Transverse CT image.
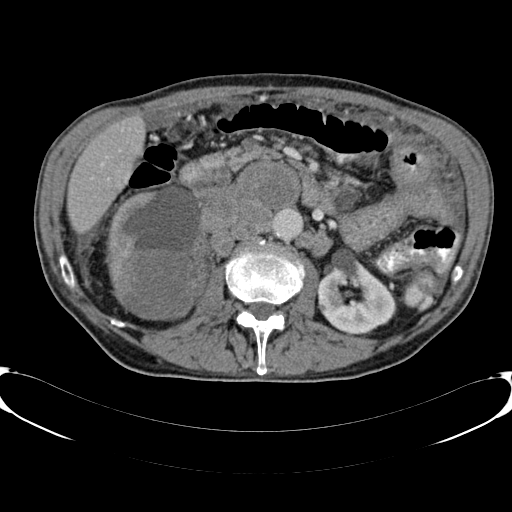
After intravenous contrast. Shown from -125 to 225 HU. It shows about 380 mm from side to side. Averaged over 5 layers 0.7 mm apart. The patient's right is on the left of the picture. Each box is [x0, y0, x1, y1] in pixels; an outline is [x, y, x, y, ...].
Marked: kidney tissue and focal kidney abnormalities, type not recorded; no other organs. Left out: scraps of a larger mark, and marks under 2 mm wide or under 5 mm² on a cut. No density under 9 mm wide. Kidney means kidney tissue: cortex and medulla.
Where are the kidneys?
Right kidney tissue: outline [138, 194, 154, 194, 154, 198, 152, 199, 150, 204, 135, 217, 133, 217, 125, 225, 124, 228, 125, 233, 131, 239, 133, 244, 141, 250, 135, 253, 125, 265, 123, 271, 122, 300, 115, 290, 109, 268, 109, 226, 117, 209, 127, 199]. Left kidney tissue: outline [355, 259, 367, 271, 369, 271, 383, 283, 390, 292, 395, 303, 395, 312, 386, 324, 380, 326, 369, 333, 364, 334, 346, 333, 335, 328, 324, 317, 322, 312, 325, 309, 324, 307, 322, 305, 319, 305, 318, 301, 318, 290, 322, 280, 334, 270, 334, 267, 342, 270, 345, 275, 353, 275, 356, 272].
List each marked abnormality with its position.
- Abnormality of the right kidney, 66 by 58 mm, outline [138, 251, 175, 251, 181, 253, 195, 253, 203, 259, 205, 263, 205, 282, 202, 291, 191, 309, 178, 320, 153, 320, 141, 318, 133, 312, 131, 312, 123, 301, 123, 270, 126, 262, 131, 258, 134, 253]; mean about 30 HU, hypodense to the adjacent parenchyma (65 HU).
- Left renal abnormality, at [318, 304, 326, 312]; under 5 mm on this cut.
- Abnormality of the left kidney, anterior part, 22 by 17 mm, at [331, 248, 357, 277]; mean about 10 HU, close to water in density, darker than the nearby kidney tissue (about 110 HU).